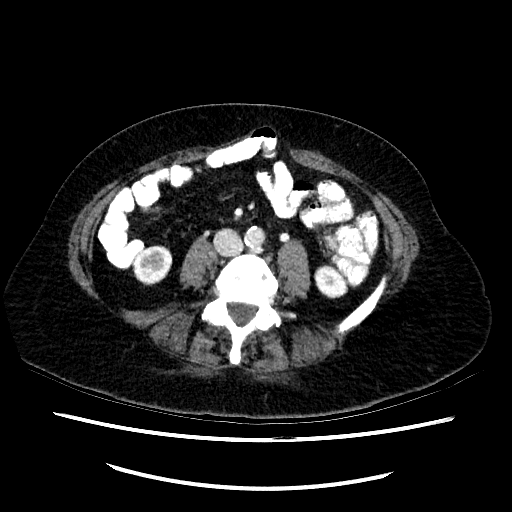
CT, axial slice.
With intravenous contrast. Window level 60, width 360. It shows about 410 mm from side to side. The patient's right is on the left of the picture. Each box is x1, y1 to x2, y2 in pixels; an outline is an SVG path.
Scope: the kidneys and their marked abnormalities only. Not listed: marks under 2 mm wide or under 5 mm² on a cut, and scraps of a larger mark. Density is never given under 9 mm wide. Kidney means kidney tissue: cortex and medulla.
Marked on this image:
Right kidney tissue: x1=132 y1=244 x2=174 y2=285, at the level of its lower pole. Left kidney tissue: x1=314 y1=265 x2=348 y2=299, at the level of its lower pole.
No focal abnormality is marked in either kidney on this image.